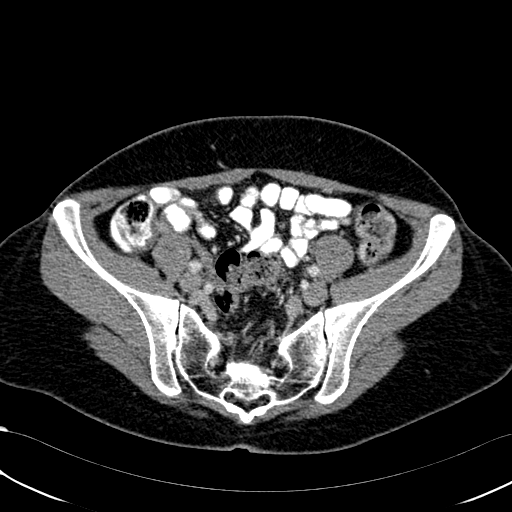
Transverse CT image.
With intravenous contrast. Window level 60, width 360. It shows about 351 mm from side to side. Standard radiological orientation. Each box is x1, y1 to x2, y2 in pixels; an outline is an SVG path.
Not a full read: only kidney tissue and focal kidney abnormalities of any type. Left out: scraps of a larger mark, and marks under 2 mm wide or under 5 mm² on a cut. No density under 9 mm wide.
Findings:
No kidney is on this slice, which lies about 9 cm below the level of the kidneys.